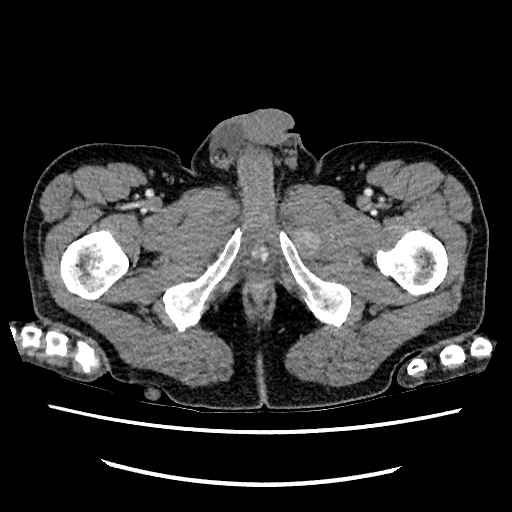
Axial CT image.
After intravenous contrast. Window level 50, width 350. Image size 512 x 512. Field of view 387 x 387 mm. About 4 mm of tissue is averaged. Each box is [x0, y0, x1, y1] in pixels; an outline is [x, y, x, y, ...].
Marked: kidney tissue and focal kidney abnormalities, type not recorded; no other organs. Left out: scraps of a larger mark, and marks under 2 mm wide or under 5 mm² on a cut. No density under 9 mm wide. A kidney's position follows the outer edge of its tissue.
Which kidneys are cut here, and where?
No kidney is on this slice, which lies about 24 cm below the level of the kidney.
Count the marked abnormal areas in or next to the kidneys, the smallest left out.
None.